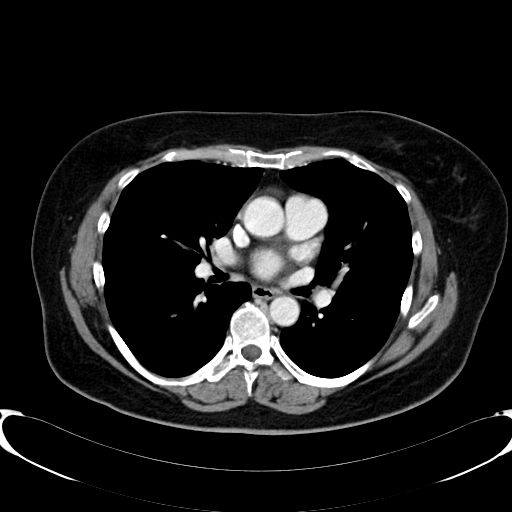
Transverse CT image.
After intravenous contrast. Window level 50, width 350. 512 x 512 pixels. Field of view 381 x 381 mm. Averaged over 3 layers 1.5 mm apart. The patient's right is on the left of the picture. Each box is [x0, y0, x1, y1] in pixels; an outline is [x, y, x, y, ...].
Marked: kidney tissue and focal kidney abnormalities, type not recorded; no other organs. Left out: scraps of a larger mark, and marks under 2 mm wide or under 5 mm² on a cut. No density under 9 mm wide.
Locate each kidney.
The slice lies above the level of the kidneys, by about 15 cm; no kidney tissue is cut.
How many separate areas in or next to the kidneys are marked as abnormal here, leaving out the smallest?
None.